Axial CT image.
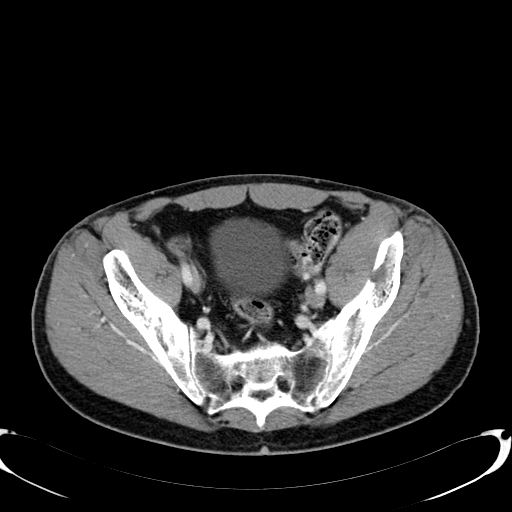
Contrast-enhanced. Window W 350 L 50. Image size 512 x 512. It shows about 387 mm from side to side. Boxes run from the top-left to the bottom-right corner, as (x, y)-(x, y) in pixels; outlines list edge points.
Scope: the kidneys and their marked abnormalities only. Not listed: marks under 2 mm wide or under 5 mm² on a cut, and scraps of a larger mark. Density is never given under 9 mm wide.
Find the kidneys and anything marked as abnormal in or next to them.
This slice is roughly 16 cm below the level of the kidney and shows no kidney.